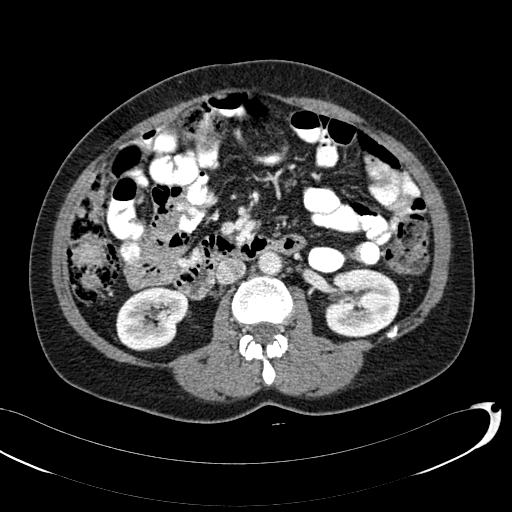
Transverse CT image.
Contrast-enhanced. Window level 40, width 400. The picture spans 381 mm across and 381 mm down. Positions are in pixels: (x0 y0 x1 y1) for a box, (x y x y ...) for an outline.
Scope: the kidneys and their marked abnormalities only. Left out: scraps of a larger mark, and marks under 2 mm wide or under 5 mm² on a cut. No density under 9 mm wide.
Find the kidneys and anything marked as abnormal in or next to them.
The right renal parenchyma is at (115 286 190 351). The left renal parenchyma is at (325 267 402 338); the slice crosses its middle third.
No focal abnormality is marked in either kidney on this image.